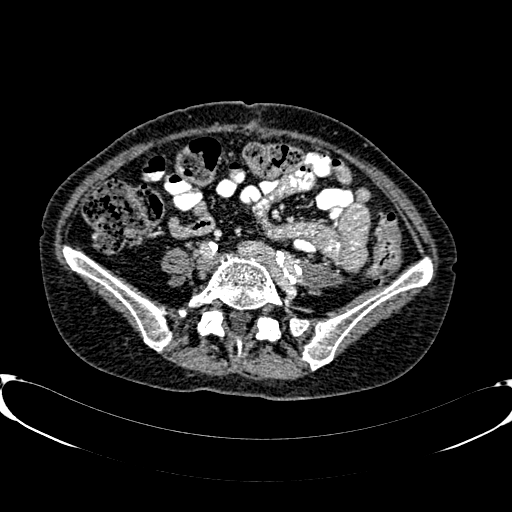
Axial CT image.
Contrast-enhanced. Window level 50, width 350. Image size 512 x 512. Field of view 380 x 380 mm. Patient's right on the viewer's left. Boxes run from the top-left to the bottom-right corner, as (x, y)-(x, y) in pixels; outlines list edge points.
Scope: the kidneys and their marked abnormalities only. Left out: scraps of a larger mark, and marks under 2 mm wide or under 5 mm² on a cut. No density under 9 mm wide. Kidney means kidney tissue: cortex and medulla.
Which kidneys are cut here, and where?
No kidney is on this slice, which lies less than 3 cm below the level of the kidney.
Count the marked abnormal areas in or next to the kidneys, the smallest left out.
None.